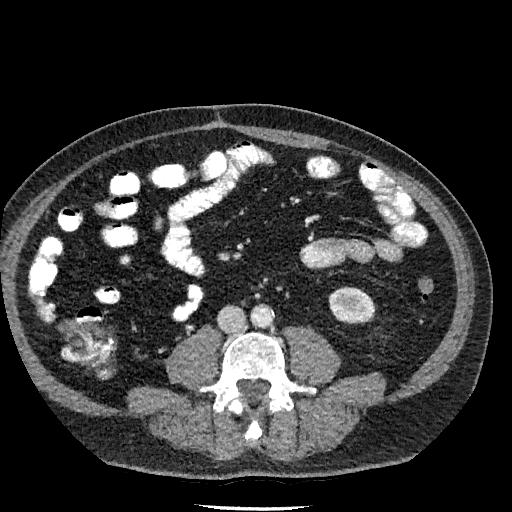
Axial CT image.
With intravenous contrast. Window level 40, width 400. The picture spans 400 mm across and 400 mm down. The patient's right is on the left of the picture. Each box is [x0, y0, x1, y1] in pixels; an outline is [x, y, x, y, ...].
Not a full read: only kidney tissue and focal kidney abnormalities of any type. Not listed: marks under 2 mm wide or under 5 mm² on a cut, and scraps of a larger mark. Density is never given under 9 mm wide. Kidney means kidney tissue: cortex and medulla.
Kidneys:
No right kidney on this image. Left kidney tissue: outline [348, 288, 356, 288, 360, 290, 370, 299, 373, 310, 370, 318, 359, 322, 351, 322, 340, 318, 331, 310, 330, 300, 333, 293]; the slice crosses its lower pole.
The left kidney shows no marked focal abnormality here.